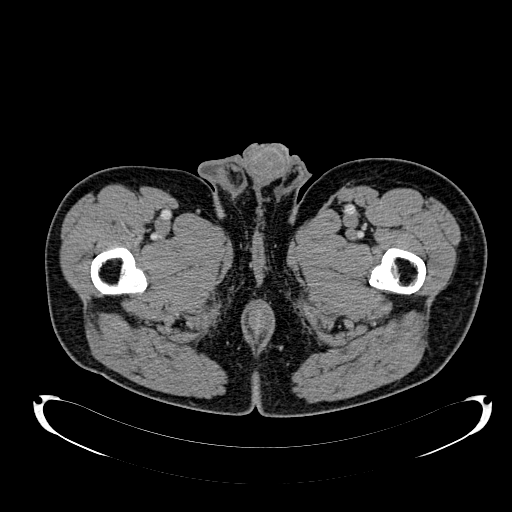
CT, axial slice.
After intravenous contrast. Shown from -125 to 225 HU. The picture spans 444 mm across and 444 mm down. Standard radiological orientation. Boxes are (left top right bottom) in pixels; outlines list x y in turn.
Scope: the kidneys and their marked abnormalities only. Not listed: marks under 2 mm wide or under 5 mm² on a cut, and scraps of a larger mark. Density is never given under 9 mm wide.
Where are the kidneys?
This slice is roughly 24 cm below the level of the kidneys and shows no kidney.
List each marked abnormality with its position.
None.